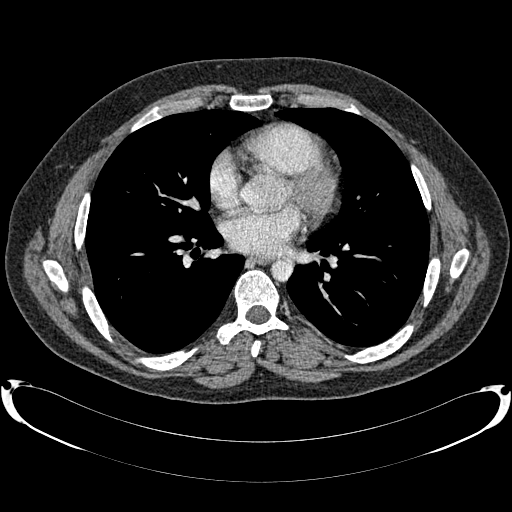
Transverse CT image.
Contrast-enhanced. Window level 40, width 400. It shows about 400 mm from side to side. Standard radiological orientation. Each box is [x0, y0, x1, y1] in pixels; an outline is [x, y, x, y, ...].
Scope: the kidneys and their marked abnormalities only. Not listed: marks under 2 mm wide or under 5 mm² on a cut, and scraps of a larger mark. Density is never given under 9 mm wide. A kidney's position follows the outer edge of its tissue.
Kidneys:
No kidney is on this slice, which lies about 14 cm above the level of the kidneys.